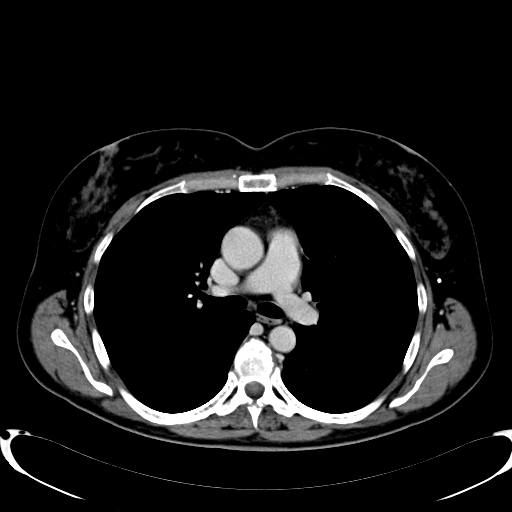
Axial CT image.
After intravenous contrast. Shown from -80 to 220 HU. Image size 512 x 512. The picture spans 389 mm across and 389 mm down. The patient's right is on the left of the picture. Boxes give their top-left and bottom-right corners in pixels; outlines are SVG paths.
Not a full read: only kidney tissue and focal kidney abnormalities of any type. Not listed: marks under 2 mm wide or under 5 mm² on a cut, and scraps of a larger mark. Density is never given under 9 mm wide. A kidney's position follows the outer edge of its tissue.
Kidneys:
The slice lies above the level of the kidneys, by about 14 cm; no kidney tissue is cut.